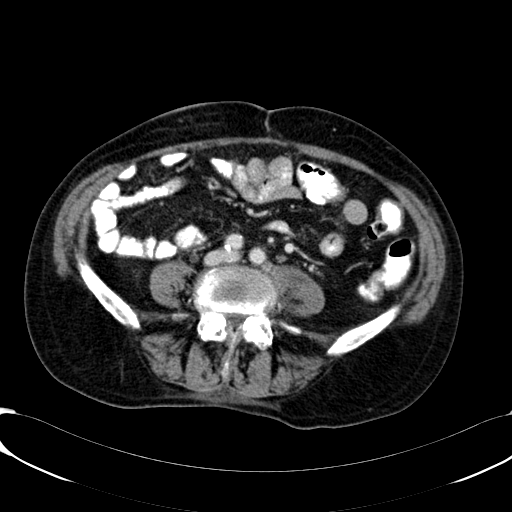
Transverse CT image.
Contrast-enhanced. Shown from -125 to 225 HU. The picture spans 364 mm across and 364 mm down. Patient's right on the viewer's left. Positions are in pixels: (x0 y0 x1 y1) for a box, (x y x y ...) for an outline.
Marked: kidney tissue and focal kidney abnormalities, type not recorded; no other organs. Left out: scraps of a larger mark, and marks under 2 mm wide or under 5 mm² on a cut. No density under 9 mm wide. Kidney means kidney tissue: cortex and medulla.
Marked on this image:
This slice is less than 3 cm below the level of the kidneys and shows no kidney.